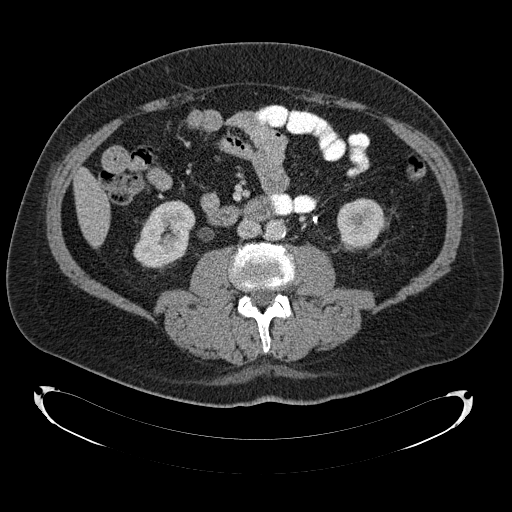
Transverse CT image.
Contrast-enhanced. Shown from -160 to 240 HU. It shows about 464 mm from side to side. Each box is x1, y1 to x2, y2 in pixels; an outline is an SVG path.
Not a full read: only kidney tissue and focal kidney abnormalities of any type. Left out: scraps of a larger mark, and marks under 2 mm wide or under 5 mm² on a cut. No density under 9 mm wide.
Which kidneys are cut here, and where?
Right kidney tissue: outline M170 200L185 203L190 207L194 215V226L188 236L187 250L182 258L173 262L169 266L162 268L145 266L135 259L134 248L141 237L146 220L154 210Z, at the level of its lower pole. Left kidney tissue: outline M358 199H367L379 204L385 215L386 223L380 235L373 244L366 247L350 248L345 246L341 240V233L337 225L338 214L341 207Z.
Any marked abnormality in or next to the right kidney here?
No. The right kidney shows no marked lesion here.
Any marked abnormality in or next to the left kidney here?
No. No lesion is recorded in the left kidney on this cut.